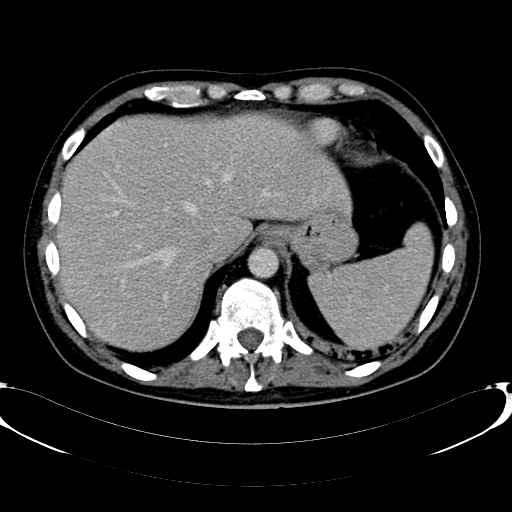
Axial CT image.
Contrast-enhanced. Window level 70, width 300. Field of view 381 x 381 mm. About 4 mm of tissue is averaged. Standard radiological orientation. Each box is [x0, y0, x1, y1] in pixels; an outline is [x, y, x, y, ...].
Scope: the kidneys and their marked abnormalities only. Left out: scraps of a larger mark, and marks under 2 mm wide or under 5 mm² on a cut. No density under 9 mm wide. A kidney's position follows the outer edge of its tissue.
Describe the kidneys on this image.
The slice lies above the level of the kidneys, by less than 3 cm; no kidney tissue is cut.